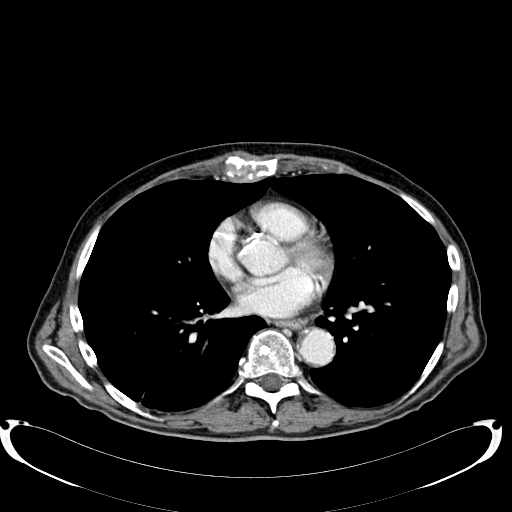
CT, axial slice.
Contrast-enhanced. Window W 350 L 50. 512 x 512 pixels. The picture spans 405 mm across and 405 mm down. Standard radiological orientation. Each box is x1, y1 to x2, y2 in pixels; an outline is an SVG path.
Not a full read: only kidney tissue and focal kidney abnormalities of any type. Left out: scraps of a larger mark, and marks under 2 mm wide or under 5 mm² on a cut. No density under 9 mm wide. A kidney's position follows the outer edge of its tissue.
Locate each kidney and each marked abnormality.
No kidney is on this slice, which lies roughly 13 cm above the level of the kidney.